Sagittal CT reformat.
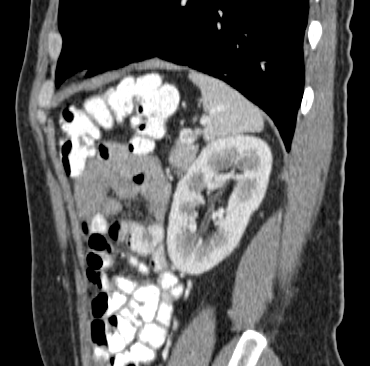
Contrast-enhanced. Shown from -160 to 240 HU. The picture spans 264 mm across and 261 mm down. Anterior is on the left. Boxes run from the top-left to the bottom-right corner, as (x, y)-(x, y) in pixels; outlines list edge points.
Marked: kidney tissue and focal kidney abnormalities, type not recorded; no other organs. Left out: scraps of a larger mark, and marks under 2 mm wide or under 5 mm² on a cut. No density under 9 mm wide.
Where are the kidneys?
Left kidney tissue: (164, 133)-(275, 278).
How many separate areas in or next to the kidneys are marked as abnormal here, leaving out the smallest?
None.
No focal abnormality is marked in the left kidney on this image.